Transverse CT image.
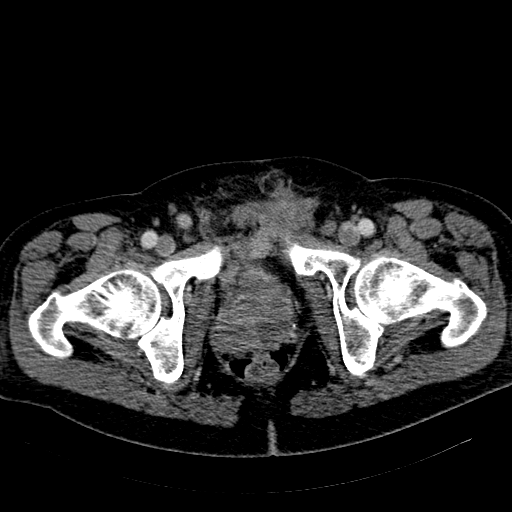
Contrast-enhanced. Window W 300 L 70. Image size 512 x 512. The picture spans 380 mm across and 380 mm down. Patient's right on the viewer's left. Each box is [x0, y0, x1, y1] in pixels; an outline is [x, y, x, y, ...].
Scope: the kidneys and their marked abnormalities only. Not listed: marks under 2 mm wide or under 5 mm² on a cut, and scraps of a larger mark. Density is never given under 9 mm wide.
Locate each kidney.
No kidney is on this slice, which lies roughly 18 cm below the level of the kidneys.
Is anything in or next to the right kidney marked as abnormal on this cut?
No.
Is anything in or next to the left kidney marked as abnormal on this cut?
No.